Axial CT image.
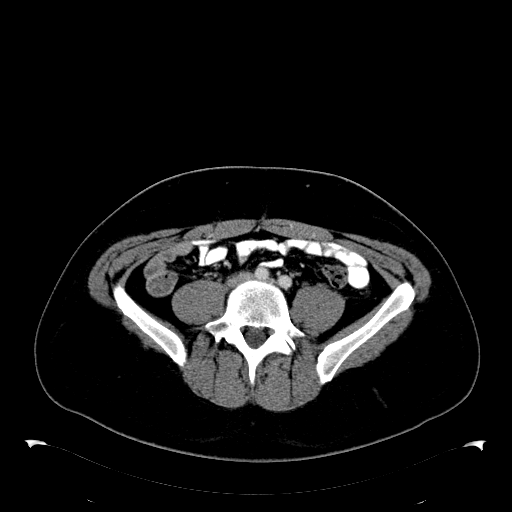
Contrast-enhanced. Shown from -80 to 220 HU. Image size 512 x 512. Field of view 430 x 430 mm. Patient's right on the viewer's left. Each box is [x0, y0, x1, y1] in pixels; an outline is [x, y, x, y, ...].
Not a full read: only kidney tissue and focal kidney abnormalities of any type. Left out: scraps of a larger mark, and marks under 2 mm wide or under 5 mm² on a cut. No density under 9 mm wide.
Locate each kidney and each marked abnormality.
This slice is about 6 cm below the level of the kidneys and shows no kidney.